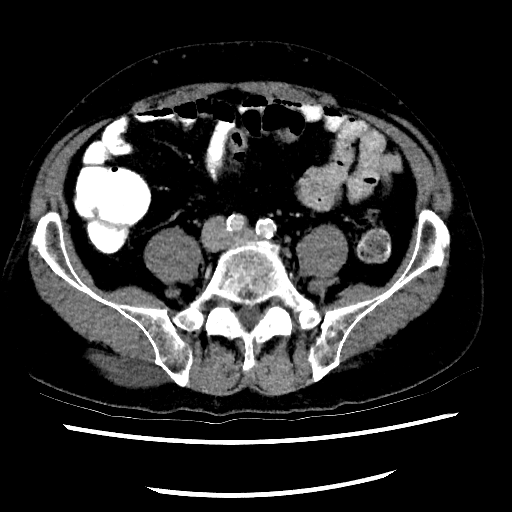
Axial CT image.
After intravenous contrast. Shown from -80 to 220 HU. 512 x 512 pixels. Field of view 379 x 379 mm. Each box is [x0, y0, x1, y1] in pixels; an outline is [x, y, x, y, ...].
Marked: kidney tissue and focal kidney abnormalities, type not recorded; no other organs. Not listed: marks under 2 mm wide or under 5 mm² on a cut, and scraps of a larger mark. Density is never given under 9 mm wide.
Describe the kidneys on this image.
No kidney is on this slice, which lies about 7 cm below the level of the kidneys.